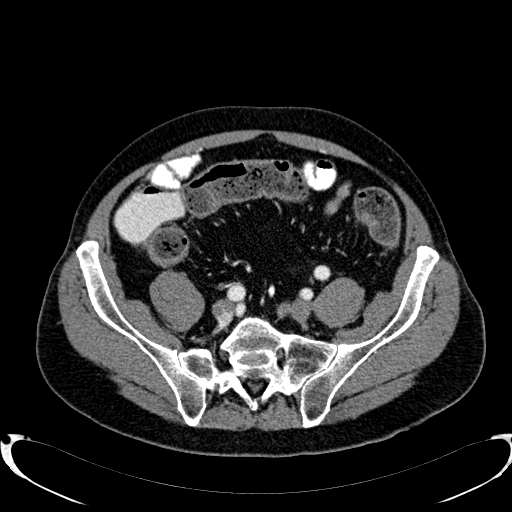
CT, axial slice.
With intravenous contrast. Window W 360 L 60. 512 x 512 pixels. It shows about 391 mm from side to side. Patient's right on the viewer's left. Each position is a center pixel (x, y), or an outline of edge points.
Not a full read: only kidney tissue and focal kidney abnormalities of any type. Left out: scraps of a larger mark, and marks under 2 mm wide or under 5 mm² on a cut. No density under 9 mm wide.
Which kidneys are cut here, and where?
The slice lies below the level of the kidney, by about 7 cm; no kidney tissue is cut.
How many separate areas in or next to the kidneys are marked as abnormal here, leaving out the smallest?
None.